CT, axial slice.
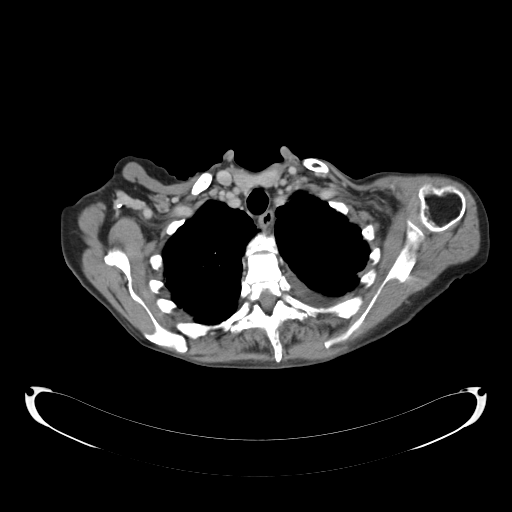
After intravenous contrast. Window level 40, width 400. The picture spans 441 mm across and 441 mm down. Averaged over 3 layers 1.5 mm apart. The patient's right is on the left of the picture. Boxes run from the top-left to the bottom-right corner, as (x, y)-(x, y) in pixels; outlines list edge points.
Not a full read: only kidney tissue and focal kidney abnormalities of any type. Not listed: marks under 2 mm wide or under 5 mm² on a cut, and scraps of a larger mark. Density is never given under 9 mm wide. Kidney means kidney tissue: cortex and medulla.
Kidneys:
This slice is about 19 cm above the level of the kidneys and shows no kidney.